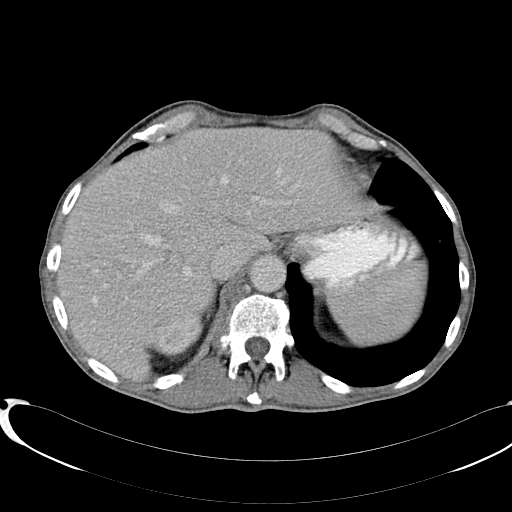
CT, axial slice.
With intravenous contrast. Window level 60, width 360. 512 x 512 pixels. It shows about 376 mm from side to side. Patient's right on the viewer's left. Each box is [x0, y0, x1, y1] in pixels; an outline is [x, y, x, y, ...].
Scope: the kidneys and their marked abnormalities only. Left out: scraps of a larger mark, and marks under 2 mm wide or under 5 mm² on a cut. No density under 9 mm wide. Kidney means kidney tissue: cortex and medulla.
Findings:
The right renal parenchyma is at [153, 313, 204, 356]. The left kidney is not seen on this cut.
No focal abnormality is marked in the right kidney on this image.